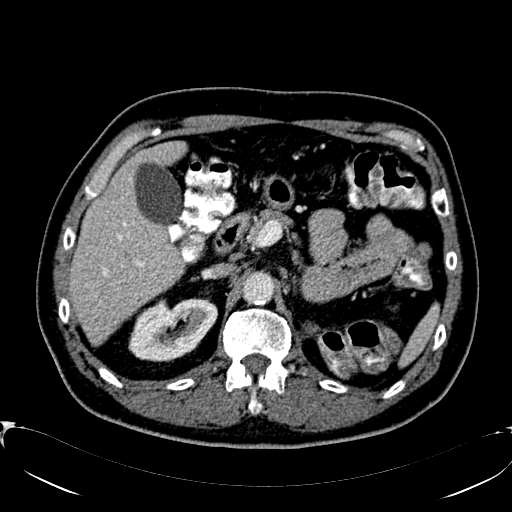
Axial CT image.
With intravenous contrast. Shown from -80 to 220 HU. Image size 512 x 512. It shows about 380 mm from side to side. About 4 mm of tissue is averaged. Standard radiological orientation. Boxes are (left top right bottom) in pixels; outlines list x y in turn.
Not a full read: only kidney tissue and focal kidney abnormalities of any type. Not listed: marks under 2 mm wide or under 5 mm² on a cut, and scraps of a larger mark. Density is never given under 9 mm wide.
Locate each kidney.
The right renal parenchyma is at (128 297 220 362); the slice crosses its upper pole. There is no left kidney.
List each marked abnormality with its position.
No focal abnormality is marked in the right kidney on this image.